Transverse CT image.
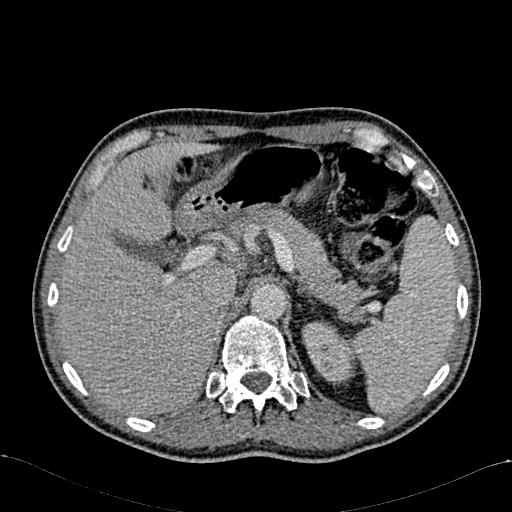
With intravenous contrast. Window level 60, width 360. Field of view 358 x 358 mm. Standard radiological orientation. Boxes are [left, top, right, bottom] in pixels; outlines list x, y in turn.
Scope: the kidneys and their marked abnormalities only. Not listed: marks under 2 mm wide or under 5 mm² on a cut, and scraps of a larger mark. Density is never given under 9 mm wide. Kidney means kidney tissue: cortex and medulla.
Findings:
No right kidney on this image. Left kidney [300, 318, 357, 385]; the slice crosses its upper pole.
No focal abnormality is marked in the left kidney on this image.